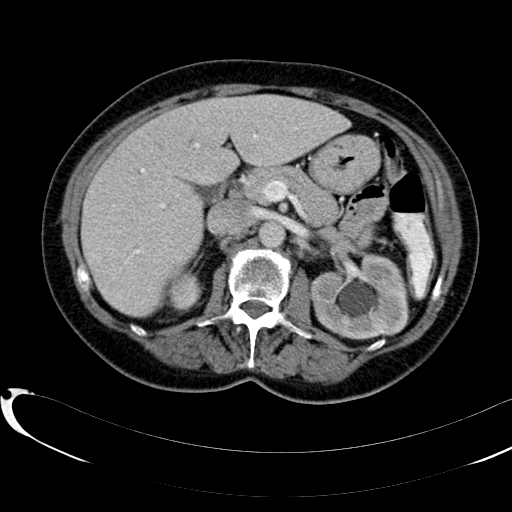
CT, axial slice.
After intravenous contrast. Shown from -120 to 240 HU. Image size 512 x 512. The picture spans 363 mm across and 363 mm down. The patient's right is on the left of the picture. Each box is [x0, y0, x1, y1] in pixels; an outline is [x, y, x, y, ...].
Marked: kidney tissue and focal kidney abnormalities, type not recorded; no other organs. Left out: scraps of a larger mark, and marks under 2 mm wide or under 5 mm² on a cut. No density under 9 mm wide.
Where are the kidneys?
The right renal parenchyma is at [170, 274, 202, 311]. The left renal parenchyma is at [309, 252, 409, 342].
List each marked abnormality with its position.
No focal abnormality is marked in either kidney on this image.